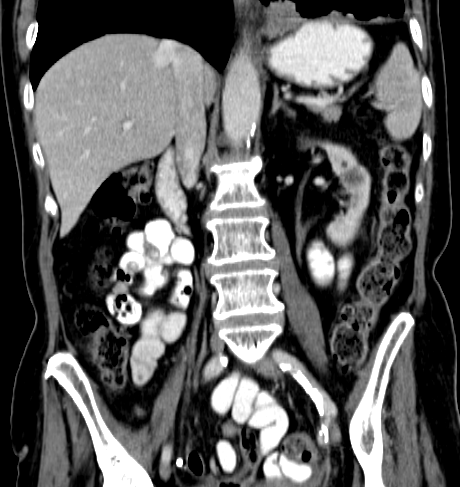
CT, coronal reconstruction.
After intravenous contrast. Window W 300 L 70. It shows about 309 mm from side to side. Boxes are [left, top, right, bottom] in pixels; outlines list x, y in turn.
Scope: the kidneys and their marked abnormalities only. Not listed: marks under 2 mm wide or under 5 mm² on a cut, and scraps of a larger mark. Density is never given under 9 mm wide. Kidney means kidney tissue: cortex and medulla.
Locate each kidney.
No right kidney on this image. Left kidney tissue: [320, 141, 373, 247].
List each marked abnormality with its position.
Left renal lesion, at [340, 160, 348, 169]; under 5 mm on this cut.
1.2 x 1.0 cm lesion of the left kidney, mid portion, at [342, 169, 363, 185]; mean about 35 HU, darker than the nearby kidney tissue (about 105 HU).